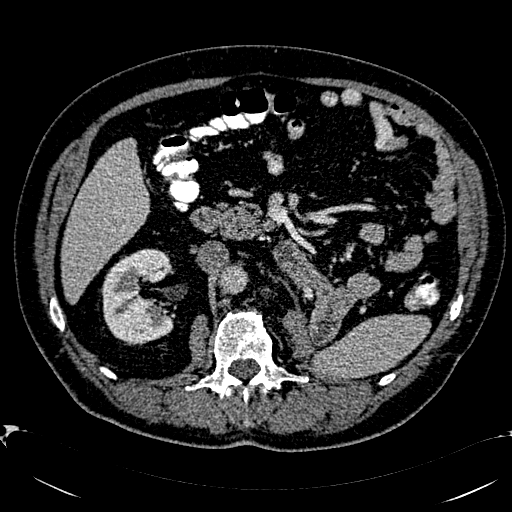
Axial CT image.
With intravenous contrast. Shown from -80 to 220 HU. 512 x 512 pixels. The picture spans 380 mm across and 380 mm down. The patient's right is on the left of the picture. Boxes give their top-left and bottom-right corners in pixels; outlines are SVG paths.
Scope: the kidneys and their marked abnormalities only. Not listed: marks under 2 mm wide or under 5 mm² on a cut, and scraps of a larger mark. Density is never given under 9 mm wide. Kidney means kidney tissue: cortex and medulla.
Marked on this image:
The right renal parenchyma is at x1=100 y1=247 x2=174 y2=346, cut through its interpolar region. The left kidney is absent.
No lesion is recorded in the right kidney on this cut.